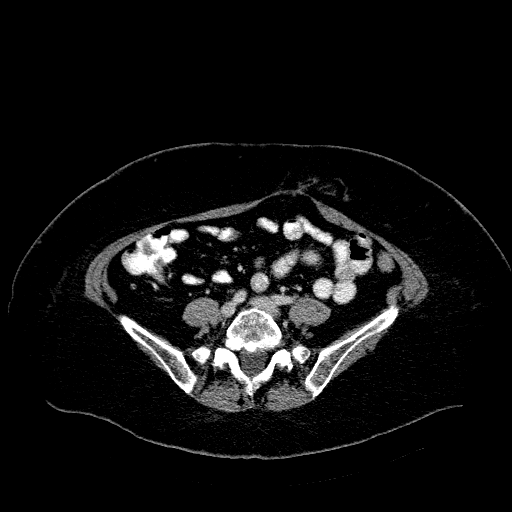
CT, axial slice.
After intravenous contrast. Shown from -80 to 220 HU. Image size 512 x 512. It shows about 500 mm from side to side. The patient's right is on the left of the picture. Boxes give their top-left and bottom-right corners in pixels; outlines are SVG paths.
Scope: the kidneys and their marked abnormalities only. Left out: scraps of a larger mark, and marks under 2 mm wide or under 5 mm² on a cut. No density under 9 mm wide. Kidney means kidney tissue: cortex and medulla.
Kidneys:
This slice is about 7 cm below the level of the kidneys and shows no kidney.